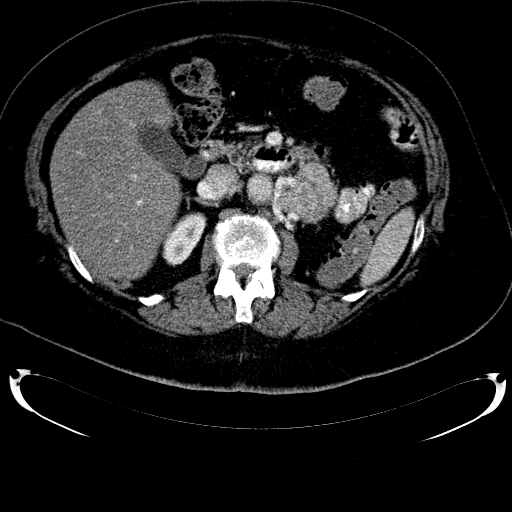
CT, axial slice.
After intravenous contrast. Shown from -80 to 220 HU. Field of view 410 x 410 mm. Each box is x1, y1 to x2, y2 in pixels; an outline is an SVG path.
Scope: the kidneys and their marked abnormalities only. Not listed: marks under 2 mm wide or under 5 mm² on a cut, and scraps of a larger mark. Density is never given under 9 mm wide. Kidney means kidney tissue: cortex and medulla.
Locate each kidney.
Right kidney tissue: outline M189 215L203 216L206 219L205 229L201 233L198 240L191 249L188 257L185 260L181 262H170L165 256L166 238L176 227L178 222Z. The left kidney is not seen on this cut.
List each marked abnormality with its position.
The right kidney shows no marked lesion here.